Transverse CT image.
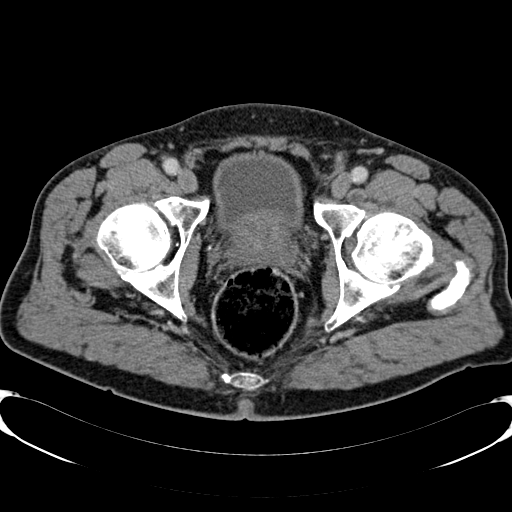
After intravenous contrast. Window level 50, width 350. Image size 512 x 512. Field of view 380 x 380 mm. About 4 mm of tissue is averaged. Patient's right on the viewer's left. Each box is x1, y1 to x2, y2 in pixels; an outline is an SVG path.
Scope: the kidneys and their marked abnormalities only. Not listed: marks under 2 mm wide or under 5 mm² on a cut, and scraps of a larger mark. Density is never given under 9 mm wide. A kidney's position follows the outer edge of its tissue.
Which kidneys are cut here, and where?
The slice lies below the level of the kidneys, by about 16 cm; no kidney tissue is cut.
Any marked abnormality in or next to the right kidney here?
No.
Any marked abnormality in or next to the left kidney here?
No.